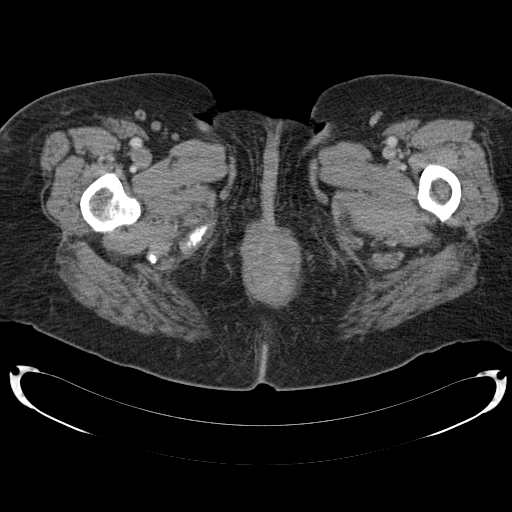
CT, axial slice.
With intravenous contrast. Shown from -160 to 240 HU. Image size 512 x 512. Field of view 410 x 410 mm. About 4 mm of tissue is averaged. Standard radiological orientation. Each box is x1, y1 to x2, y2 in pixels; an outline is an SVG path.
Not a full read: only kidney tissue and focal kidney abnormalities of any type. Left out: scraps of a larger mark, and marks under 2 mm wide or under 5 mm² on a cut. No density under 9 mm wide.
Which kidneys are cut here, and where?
This slice is roughly 23 cm below the level of the kidney and shows no kidney.
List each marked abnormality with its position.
None.